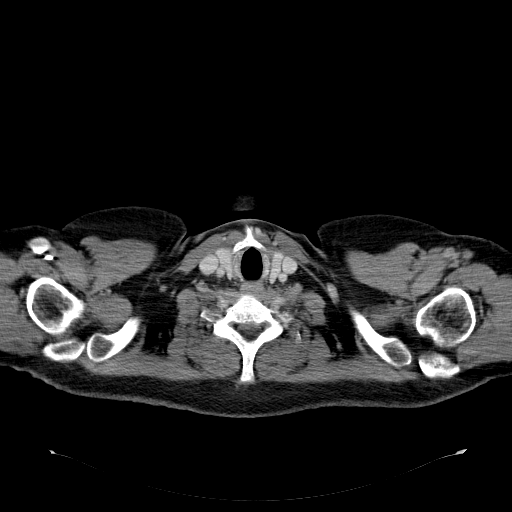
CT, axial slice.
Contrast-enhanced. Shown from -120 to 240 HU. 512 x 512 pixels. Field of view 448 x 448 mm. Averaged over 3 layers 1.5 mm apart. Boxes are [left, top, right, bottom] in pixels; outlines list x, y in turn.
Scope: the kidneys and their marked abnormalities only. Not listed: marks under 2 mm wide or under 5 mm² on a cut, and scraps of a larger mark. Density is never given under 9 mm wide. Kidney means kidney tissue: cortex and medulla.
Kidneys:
The slice lies above the level of the kidneys, by about 31 cm; no kidney tissue is cut.